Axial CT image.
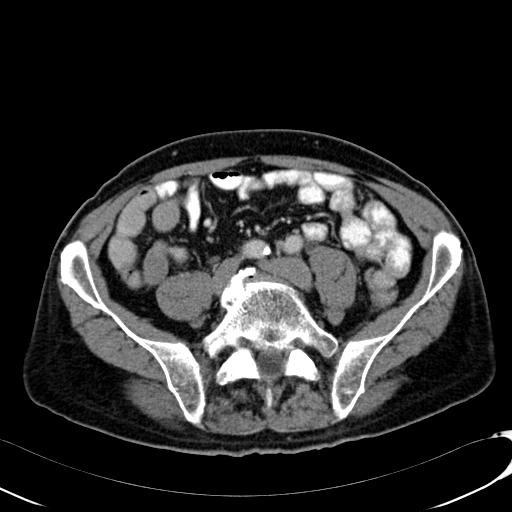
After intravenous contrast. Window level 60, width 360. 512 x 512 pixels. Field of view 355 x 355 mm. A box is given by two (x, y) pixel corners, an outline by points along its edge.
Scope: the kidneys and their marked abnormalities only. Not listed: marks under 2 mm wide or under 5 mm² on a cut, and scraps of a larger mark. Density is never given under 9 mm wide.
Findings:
No kidney is on this slice, which lies roughly 5 cm below the level of the kidneys.